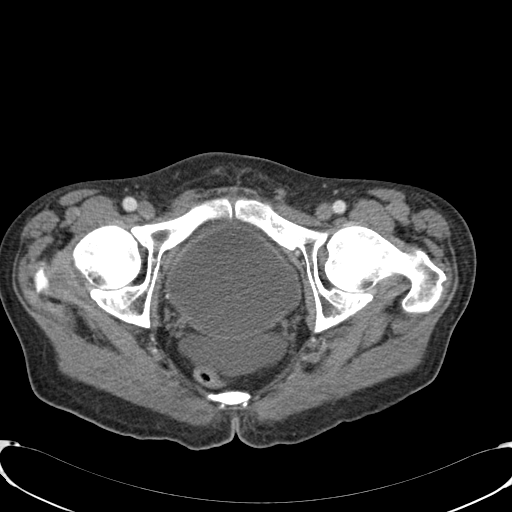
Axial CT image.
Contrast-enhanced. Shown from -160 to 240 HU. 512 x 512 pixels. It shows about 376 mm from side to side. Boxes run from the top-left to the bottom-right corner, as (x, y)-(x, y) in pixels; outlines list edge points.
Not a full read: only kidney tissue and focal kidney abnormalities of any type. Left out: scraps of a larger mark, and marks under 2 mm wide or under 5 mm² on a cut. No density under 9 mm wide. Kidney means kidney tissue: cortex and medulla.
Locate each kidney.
This slice is roughly 16 cm below the level of the kidneys and shows no kidney.
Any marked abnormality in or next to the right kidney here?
No.
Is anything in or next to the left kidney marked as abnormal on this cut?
No.